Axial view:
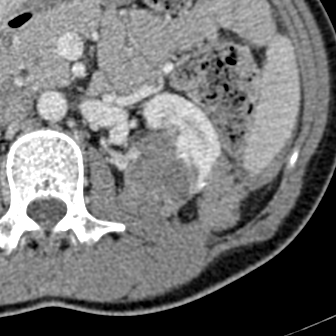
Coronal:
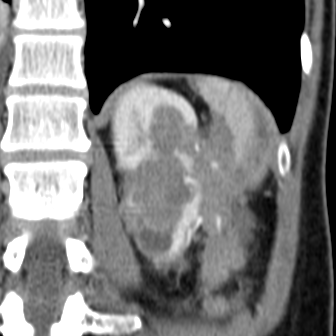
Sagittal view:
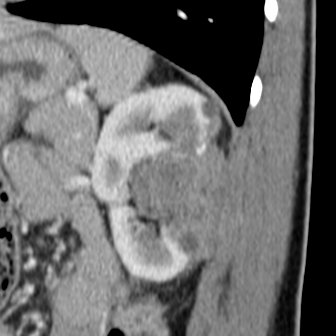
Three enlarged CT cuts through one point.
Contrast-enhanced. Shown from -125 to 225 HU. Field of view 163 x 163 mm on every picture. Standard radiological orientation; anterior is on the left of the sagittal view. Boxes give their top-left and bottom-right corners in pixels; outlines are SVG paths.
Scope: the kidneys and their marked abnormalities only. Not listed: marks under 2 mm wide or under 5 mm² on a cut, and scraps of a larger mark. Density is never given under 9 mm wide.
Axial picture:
Left kidney tissue: outline M161 94H169L181 97L182 100H185L192 106H194L205 117L208 123L211 124L219 140V156L215 162L214 169L209 175L208 184L203 189L202 193L193 197L186 193L191 183V170L187 166H185L182 159L176 155L174 150V138L170 134L152 133L146 128L145 123L143 121L149 102L156 98V95Z.
43 x 36 mm abnormality of the left kidney, posteromedial part, outline M146 134H171L174 137V149L176 154L179 157H181L185 165L191 169V184L186 191L192 197L191 201H186L175 212L161 220H153L151 217H146L143 215H137L128 212L119 203V195L125 190L126 170L131 160L134 157H142L144 156L137 152L135 146L139 138L142 135Z; average density 55 HU, darker than the nearby kidney tissue (about 135 HU). The left kidney has an abnormality of 35 x 26 mm, at x1=195 y1=155 x2=250 y2=231; average density 70 HU, darker than the nearby kidney tissue (about 145 HU).
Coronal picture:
Left kidney tissue: in two parts, outline M135 86H157L166 89L170 92H173L176 95H179L194 111L197 118V127H188L184 133L178 134L171 139H155L153 141L154 144L151 159L141 162L138 166L130 170H121L118 166L115 154V112L119 106L122 96L130 88Z and outline M190 175L200 179V183L204 186V189L199 198L196 212L189 226L187 243L185 248L170 268L167 271H159L153 261L158 259L167 251L168 247L172 242V229L182 220L180 217L182 215L181 207L190 199L191 196V193L188 190L189 187L184 180Z.
The left kidney has an abnormality of 87 x 74 mm, outline M215 117H221L227 123L230 124L229 130L234 140L232 143L233 151L239 157H245L248 155L246 149L257 137H265L269 134L271 131L264 127H271L272 130L278 135H272L270 138L273 144L270 149L264 150L260 152L266 154L269 158L263 180L255 185L249 186L248 192L246 194L239 196L241 200L239 201L238 206L233 209L234 215L227 221L232 226L231 230L234 233L233 239L235 243L232 245L235 247H239L241 249V251L244 254L245 262L241 263L239 267L234 271L225 274L216 283V287L214 290H201V280L197 277L200 273V272L196 266L189 265L198 262L200 260L199 257L201 255V251L204 248L203 237L205 231L203 225L200 221L203 215L201 213V208L204 205V200L201 197L204 187L199 184L201 181L193 176H190L184 181L189 185L191 198L188 203L181 208L183 215L180 218L182 221L172 230V243L168 248L167 252L159 259H151L142 253L141 249L135 242L132 234L127 231L126 224L124 222V217L121 211V196L124 193V184L121 179V171L131 169L141 161L150 159L153 151V139L173 138L175 135L182 133L189 126H192L196 131L200 133H207L209 131V124L213 121V118Z.
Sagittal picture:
Left kidney tissue: outline M167 85L187 86L208 99L203 104L201 109L203 115L208 117L210 123L207 129L204 131L202 137L196 139H185L183 141L185 144L179 145L173 151L167 152L164 156L157 157L150 163L140 164L138 169L134 171L140 175L131 184L134 190L138 194H146L149 196V203L138 200L127 199L122 205V208L129 211V220L135 223L136 229L142 237H146L149 235L151 223L154 224L153 233L156 237H158L160 235L161 220L169 211L167 207H171L175 211L173 214L175 217L173 222L175 225L180 226L182 230V237L179 239V243L182 249L190 257L197 261L191 271L187 272L180 278H173L169 281L156 283L148 279L133 278L128 273L116 247V242L112 229V222L110 218L111 209L96 194L91 169L98 153L100 136L106 118L111 116L112 112L126 99L135 96L143 91Z.
78 x 47 mm abnormality of the left kidney, posterior part, outline M209 100L218 102V106L221 113L219 115L221 117L222 125L218 128L219 135L215 141L216 146L224 153L226 163V174L229 182L226 185H221L218 187L221 192L222 199V205L219 211L221 213L220 217L222 220L219 227V231L208 239V241L213 245L212 249L207 251V255L202 259L196 260L189 257L181 249L178 239L182 235V232L180 227L174 225L173 223V213L175 212L170 207H167L163 204L152 203L148 199L147 195L137 194L133 190L131 183L140 174L138 173L133 172L138 168L139 164L148 163L155 157H160L166 152L172 151L178 145L184 144V139L199 138L202 135L204 130L208 126L210 121L207 117L203 116L201 107L204 102Z.
Axial x1=117 y1=132 x2=194 y2=222, coronal x1=119 y1=115 x2=280 y2=292 and sagittal x1=129 y1=98 x2=231 y2=262 show the same abnormality: left kidney, 76 x 47 x 84 mm (transverse x AP x craniocaudal).